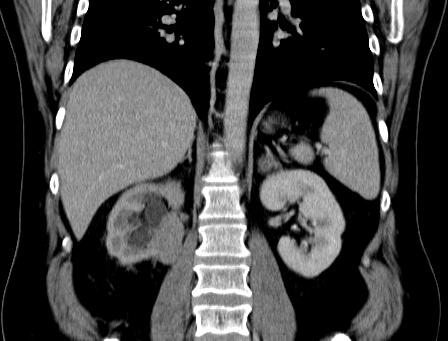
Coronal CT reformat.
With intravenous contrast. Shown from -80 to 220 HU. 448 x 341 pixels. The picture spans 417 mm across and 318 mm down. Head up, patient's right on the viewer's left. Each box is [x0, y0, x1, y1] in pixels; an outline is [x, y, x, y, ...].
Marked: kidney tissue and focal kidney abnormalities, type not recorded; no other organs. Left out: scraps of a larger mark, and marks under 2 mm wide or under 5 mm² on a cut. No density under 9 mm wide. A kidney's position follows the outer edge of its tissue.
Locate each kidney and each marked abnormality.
Right kidney tissue: in three parts, outline [165, 182, 176, 182, 180, 187, 182, 191, 182, 201, 180, 207, 175, 208, 171, 204, 170, 200, 160, 191, 151, 191, 145, 198, 140, 213, 137, 216, 130, 219, 133, 222, 133, 237, 140, 243, 144, 241, 150, 233, 159, 228, 161, 224, 165, 222, 163, 228, 156, 236, 153, 244, 152, 248, 157, 260, 149, 258, 131, 266, 121, 264, 111, 253, 109, 253, 107, 246, 107, 225, 109, 216, 113, 208, 122, 194, 130, 188, 141, 183, 161, 185], [165, 241, 185, 266] and [170, 209, 189, 224]. Left kidney tissue: [259, 168, 346, 279].
Lesion of the right kidney, medial part, 45 x 25 mm, at [151, 215, 185, 263]; about 65 HU inside.
No lesion is recorded in the left kidney on this cut.